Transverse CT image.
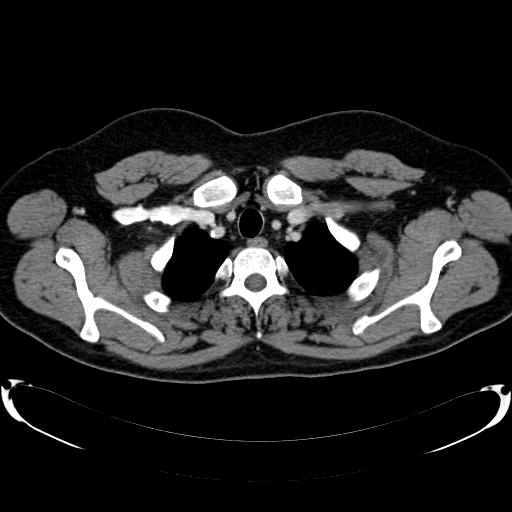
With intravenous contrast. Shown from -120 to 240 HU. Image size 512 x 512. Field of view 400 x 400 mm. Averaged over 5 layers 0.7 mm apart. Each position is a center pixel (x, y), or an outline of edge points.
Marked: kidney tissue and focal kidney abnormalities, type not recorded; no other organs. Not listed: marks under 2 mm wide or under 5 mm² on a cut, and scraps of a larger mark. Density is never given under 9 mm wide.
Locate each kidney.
No kidney is on this slice, which lies about 26 cm above the level of the kidneys.
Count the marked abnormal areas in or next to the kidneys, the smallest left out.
None.